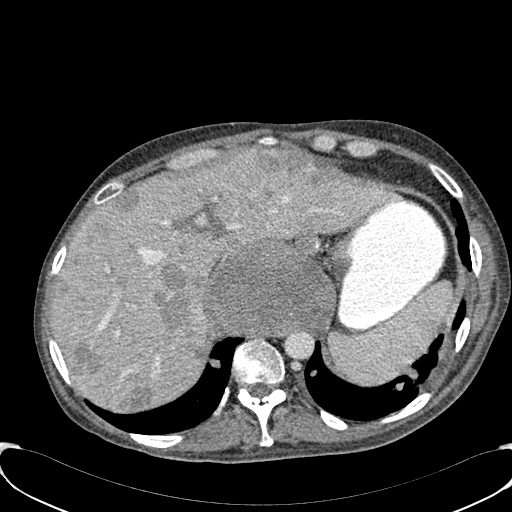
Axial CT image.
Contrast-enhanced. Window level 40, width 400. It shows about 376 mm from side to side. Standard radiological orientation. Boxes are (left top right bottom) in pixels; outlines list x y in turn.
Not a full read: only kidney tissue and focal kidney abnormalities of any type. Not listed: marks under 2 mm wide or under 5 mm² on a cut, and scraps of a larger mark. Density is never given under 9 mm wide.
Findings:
This slice is about 4 cm above the level of the kidneys and shows no kidney.